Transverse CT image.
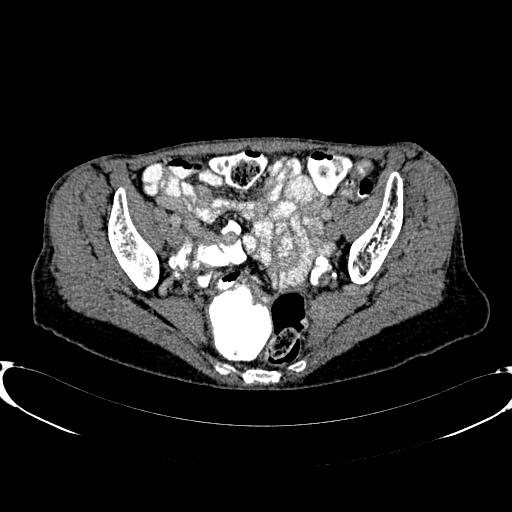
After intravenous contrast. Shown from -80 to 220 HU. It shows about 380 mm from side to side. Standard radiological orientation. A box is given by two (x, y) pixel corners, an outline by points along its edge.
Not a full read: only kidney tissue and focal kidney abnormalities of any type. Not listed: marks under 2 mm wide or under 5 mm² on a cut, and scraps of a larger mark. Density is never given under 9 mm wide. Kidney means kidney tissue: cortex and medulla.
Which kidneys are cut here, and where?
The slice lies below the level of the kidneys, by roughly 9 cm; no kidney tissue is cut.
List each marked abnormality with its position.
None.